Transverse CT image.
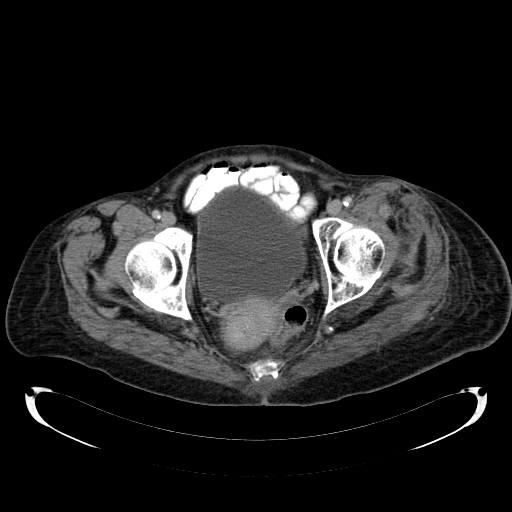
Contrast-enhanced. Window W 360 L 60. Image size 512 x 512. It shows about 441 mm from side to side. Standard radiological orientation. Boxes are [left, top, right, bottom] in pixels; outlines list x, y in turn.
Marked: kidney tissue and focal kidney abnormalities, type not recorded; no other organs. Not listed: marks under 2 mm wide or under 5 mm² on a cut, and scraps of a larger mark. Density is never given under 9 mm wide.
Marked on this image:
The slice lies below the level of the kidneys, by about 10 cm; no kidney tissue is cut.